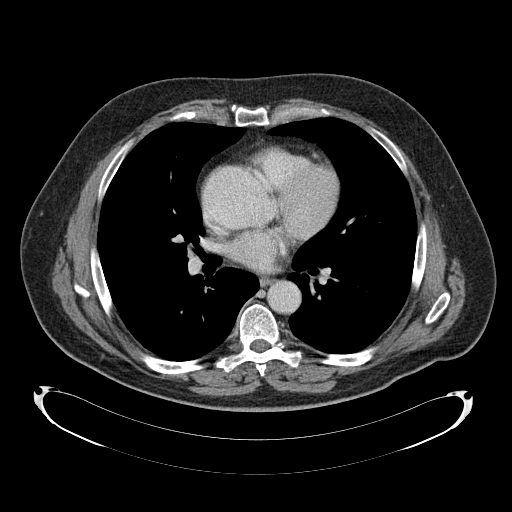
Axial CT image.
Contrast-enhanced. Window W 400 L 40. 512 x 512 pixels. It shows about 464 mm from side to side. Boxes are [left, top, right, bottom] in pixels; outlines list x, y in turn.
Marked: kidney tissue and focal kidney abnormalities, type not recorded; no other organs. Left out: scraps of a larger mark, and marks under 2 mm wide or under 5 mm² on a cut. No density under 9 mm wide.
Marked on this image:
No kidney is on this slice, which lies about 13 cm above the level of the kidneys.